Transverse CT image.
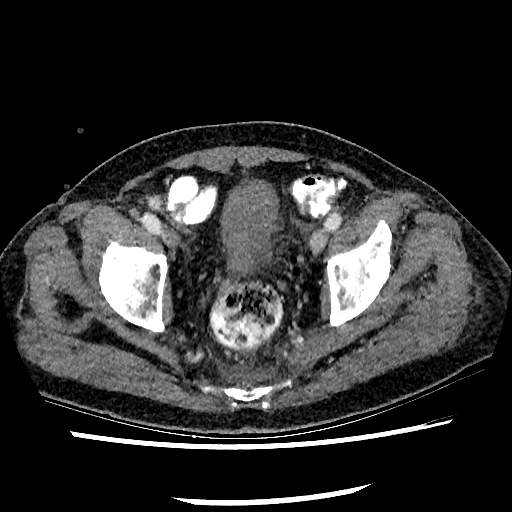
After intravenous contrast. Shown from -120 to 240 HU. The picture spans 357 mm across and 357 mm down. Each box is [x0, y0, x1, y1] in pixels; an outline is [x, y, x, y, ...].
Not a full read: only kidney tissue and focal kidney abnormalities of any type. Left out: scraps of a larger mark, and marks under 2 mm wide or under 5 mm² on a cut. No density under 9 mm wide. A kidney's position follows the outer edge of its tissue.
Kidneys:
This slice is about 9 cm below the level of the kidneys and shows no kidney.